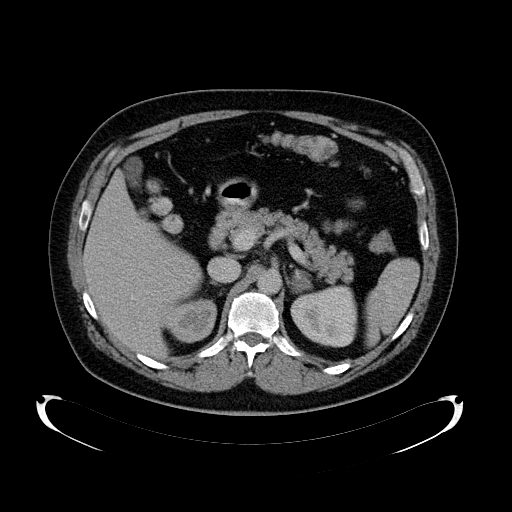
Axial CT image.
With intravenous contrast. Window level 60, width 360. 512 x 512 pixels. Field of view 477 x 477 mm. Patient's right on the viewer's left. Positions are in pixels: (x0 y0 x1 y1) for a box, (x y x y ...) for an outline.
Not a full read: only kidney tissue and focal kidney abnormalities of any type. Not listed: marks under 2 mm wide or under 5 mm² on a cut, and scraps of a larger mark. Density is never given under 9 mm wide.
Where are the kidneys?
Right kidney (162 298 218 344), cut through its upper third. Left kidney tissue: (289 285 357 349), at the level of its upper third.
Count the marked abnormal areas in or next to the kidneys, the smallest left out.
None.
No focal abnormality is marked in either kidney on this image.